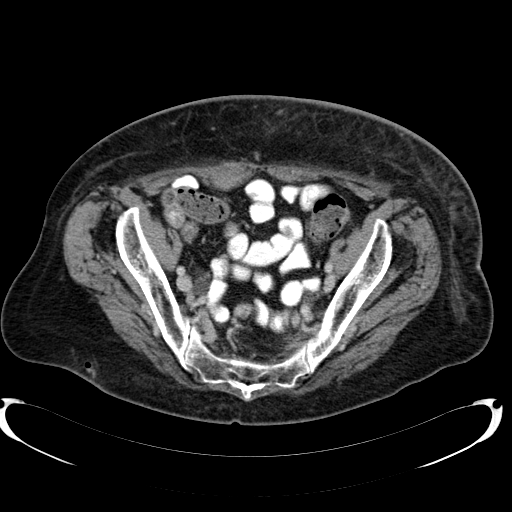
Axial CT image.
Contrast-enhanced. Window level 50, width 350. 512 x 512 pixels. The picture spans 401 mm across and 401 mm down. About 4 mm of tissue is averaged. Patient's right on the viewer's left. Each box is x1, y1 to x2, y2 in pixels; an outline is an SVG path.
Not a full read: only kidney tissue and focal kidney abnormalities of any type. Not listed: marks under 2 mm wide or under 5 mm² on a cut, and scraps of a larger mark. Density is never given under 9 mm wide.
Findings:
This slice is about 9 cm below the level of the kidneys and shows no kidney.